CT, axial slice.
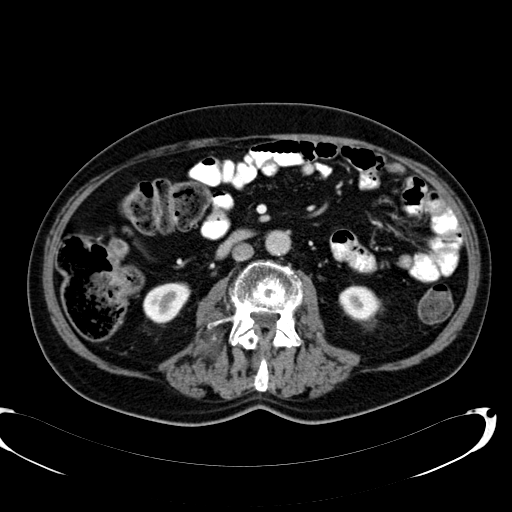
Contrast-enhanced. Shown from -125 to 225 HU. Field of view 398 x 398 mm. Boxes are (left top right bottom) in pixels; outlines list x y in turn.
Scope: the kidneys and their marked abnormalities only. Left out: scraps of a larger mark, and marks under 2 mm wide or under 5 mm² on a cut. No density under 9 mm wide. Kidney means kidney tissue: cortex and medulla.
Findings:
Right kidney tissue: (141 281 192 325), at the level of its lower pole. Left kidney tissue: (338 284 380 322), cut through its lower pole.
No focal abnormality is recorded in either kidney on this cut.